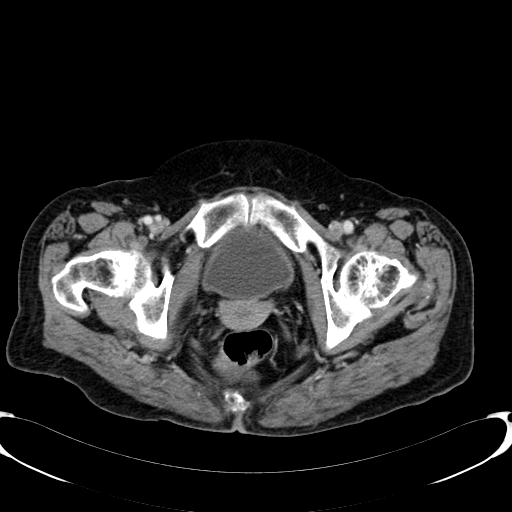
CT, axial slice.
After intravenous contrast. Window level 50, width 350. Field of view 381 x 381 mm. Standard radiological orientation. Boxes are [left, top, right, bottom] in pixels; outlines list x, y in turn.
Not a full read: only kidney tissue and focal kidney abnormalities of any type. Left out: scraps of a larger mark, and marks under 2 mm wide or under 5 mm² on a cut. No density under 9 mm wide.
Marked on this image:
The slice lies below the level of the kidney, by about 15 cm; no kidney tissue is cut.